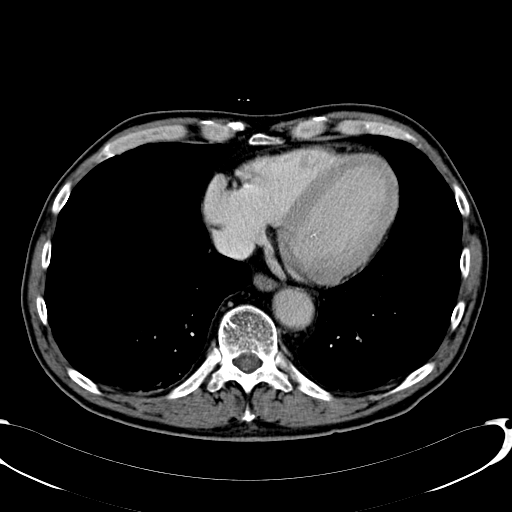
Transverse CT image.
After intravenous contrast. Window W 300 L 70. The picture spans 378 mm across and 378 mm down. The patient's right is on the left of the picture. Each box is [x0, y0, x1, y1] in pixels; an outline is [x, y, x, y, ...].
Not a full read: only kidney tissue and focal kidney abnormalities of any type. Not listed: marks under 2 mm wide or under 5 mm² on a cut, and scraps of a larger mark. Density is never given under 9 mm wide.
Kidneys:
This slice is about 8 cm above the level of the kidneys and shows no kidney.